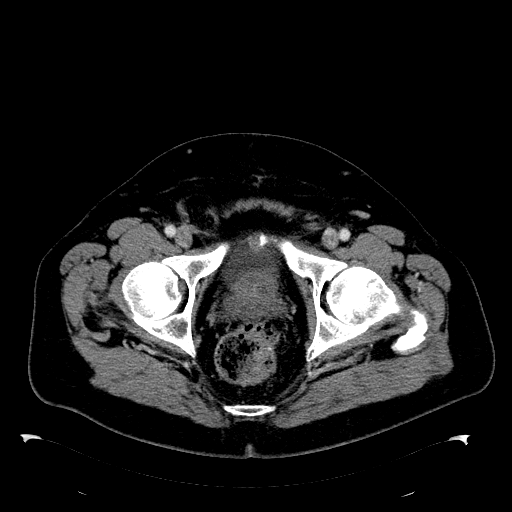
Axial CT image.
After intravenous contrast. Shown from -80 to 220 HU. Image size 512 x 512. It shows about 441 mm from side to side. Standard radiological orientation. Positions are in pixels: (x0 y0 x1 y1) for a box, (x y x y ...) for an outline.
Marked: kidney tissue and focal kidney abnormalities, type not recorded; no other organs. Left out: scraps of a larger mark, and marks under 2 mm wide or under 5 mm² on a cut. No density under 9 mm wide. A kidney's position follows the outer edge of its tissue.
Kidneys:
No kidney is on this slice, which lies about 18 cm below the level of the kidneys.